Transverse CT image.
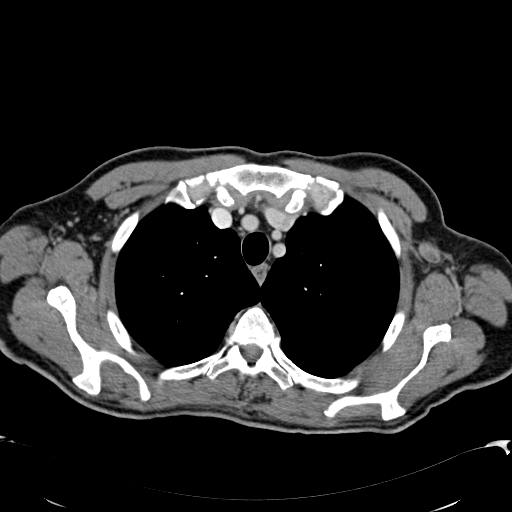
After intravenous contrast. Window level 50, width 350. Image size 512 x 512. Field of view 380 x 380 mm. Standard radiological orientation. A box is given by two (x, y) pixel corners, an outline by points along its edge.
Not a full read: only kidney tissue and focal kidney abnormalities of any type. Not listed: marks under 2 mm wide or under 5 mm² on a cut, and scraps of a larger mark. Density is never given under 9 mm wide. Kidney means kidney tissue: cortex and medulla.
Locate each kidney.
No kidney is on this slice, which lies about 21 cm above the level of the kidneys.
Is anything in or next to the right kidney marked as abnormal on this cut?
No.
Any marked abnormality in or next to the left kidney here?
No.